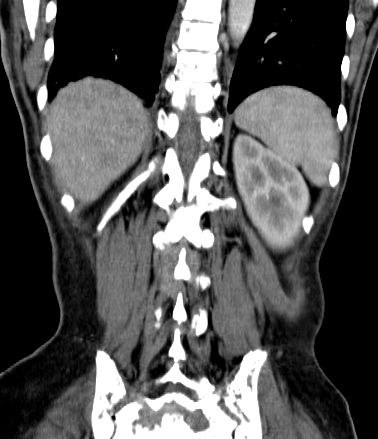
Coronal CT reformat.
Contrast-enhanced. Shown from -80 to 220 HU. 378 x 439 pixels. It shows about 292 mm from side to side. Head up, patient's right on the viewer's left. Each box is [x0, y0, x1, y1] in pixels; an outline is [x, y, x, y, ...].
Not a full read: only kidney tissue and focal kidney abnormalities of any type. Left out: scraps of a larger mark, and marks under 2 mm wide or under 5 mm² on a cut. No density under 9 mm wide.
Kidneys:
No right kidney on this image. Left kidney tissue: outline [240, 135, 247, 135, 255, 138, 260, 144, 271, 150, 287, 163, 295, 167, 306, 182, 309, 195, 308, 208, 301, 222, 299, 233, 296, 239, 288, 247, 273, 247, 266, 241, 252, 221, 251, 215, 241, 196, 241, 192, 236, 178, 235, 167, 233, 163, 235, 142].
Left renal lesion, at [271, 196, 279, 204]; only its edge is cut here.